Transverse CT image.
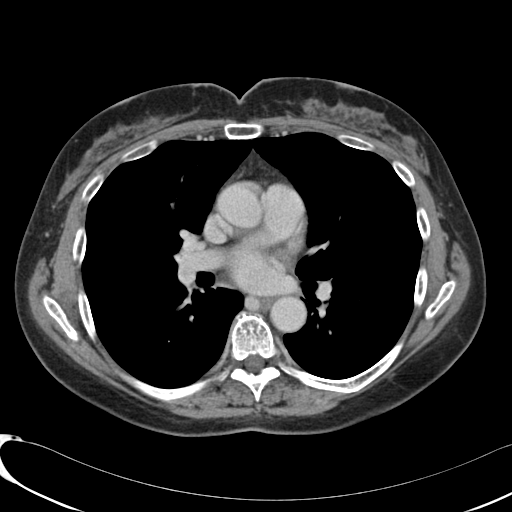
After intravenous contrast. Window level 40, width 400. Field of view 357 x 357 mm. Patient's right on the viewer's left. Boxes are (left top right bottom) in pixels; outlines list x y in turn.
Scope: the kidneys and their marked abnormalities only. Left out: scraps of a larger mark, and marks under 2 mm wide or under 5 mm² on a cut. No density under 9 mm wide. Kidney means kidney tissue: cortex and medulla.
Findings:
The slice lies above the level of the kidneys, by roughly 14 cm; no kidney tissue is cut.